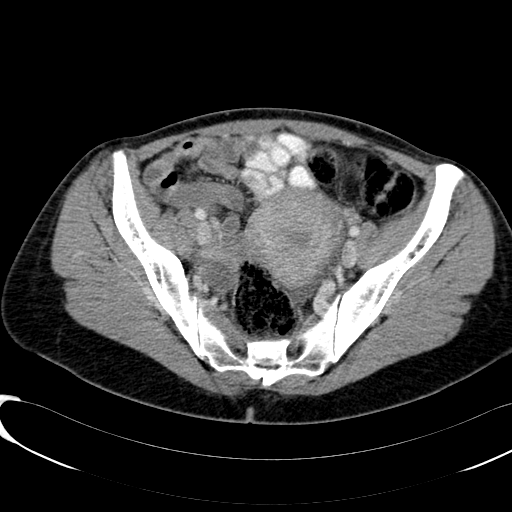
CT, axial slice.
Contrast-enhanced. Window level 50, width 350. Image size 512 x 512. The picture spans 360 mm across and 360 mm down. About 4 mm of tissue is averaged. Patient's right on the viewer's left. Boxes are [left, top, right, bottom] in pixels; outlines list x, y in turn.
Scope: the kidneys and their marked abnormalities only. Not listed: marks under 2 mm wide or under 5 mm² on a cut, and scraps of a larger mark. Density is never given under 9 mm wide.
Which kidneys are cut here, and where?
This slice is about 10 cm below the level of the kidneys and shows no kidney.
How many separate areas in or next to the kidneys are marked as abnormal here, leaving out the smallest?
None.